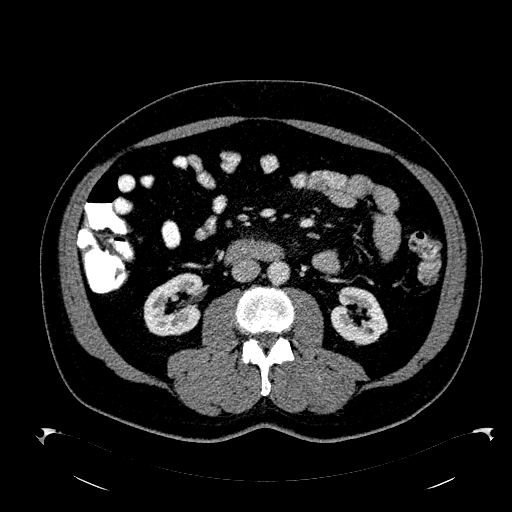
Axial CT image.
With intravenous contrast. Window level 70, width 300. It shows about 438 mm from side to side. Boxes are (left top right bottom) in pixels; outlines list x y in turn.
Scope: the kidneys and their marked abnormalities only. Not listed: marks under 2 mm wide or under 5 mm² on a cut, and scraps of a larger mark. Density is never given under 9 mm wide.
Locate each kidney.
Right kidney (142 271 204 337); the slice crosses its middle third. The left renal parenchyma is at (329 286 390 345).
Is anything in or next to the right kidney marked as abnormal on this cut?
No. The right kidney shows no marked focal abnormality here.
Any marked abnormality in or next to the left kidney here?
Yes. The left kidney has a focal abnormality of 5 x 4 mm, posterolateral part, at (367 327 375 334).